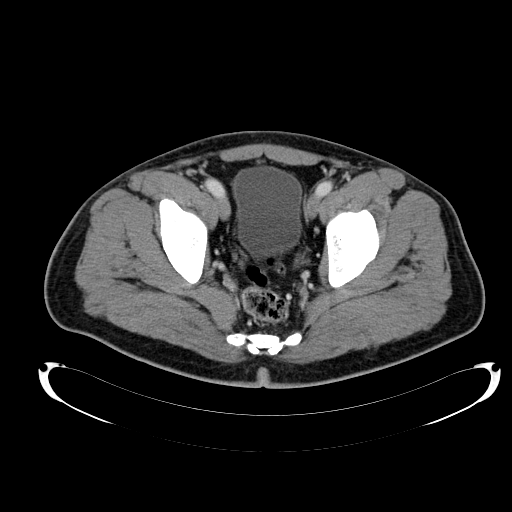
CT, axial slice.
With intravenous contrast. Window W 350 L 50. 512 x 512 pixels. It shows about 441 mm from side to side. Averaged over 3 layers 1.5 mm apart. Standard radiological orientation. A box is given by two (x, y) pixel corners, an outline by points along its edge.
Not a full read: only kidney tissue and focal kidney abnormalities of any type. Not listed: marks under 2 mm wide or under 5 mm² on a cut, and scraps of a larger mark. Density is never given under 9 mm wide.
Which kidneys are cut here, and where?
This slice is about 14 cm below the level of the kidneys and shows no kidney.
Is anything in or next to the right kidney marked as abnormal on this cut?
No.
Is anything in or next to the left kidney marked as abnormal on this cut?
No.